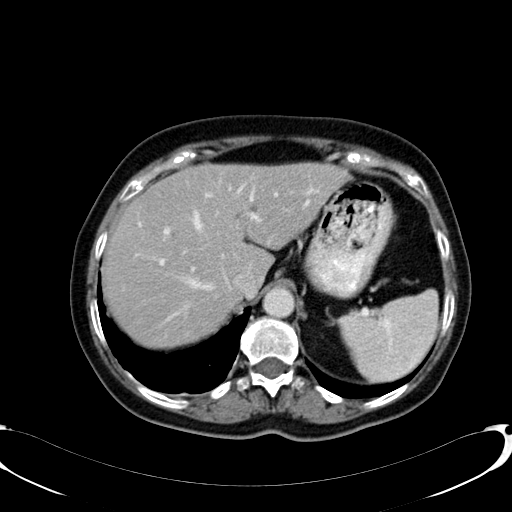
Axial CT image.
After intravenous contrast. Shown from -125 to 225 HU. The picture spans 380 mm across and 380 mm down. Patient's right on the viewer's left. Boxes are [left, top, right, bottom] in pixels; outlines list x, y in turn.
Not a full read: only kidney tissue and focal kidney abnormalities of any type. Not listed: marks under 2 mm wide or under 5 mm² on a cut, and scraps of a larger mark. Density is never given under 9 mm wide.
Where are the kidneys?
No kidney is on this slice, which lies less than 3 cm above the level of the kidneys.
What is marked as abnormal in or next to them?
None.